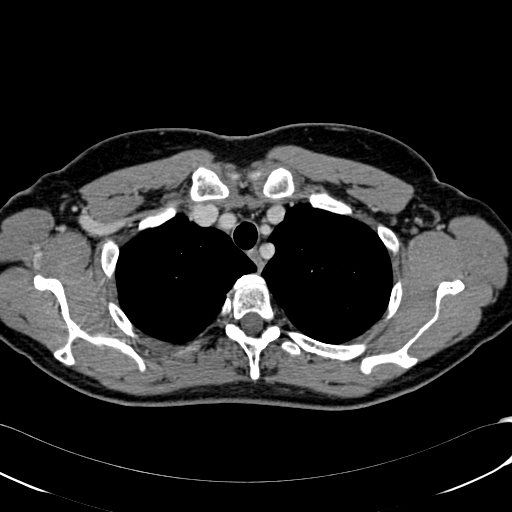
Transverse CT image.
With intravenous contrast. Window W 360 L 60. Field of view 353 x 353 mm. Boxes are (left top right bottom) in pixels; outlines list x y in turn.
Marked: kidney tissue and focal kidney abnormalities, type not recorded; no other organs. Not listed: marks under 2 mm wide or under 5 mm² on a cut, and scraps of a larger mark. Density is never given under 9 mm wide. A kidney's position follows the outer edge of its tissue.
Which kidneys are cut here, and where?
This slice is roughly 23 cm above the level of the kidneys and shows no kidney.
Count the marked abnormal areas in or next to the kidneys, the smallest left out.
None.